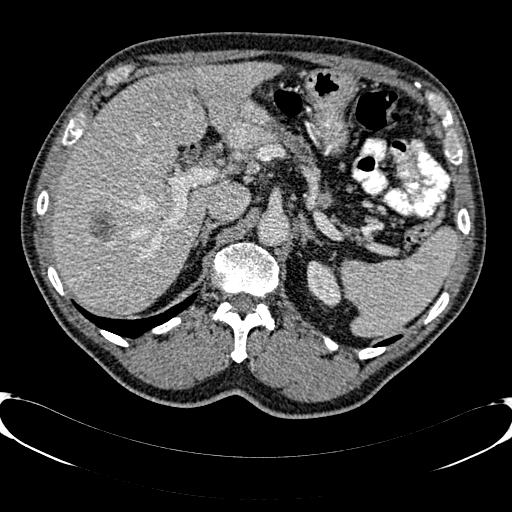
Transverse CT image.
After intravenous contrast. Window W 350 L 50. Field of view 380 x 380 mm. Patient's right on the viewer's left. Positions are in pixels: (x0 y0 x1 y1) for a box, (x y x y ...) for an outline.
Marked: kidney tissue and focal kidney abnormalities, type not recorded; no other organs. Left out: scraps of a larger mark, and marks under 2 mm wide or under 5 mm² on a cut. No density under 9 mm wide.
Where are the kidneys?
The right kidney is not seen on this cut. Left kidney (306 258 341 307), cut through its upper pole.
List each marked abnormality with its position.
No focal abnormality is marked in the left kidney on this image.